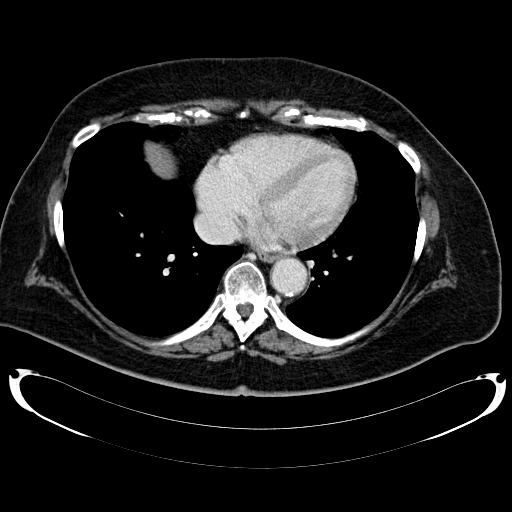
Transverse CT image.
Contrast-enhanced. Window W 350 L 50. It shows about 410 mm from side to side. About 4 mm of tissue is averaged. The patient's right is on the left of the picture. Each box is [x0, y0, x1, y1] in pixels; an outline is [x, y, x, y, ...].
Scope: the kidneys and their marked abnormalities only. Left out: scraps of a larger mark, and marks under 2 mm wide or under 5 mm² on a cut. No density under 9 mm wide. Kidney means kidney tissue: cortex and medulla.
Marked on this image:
No kidney is on this slice, which lies roughly 13 cm above the level of the kidney.